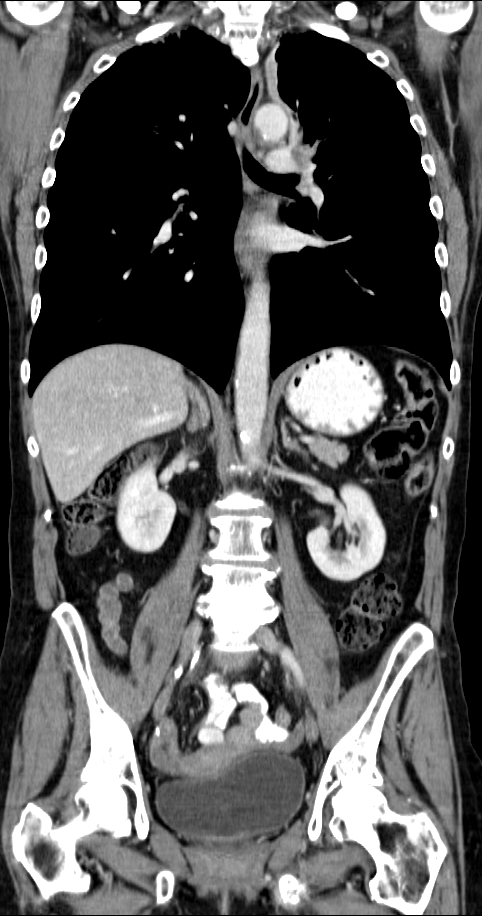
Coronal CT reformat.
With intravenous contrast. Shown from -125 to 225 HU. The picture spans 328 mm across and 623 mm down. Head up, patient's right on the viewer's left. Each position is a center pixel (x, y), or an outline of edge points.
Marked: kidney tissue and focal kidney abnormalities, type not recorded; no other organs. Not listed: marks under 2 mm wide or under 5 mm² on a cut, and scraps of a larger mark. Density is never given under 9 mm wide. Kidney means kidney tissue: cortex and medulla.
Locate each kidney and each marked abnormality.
Right kidney tissue: outline (148, 466) (154, 467) (157, 477) (158, 488) (160, 491) (171, 495) (176, 504) (176, 514) (167, 538) (161, 547) (151, 552) (142, 552) (129, 547) (123, 540) (123, 537) (119, 529) (117, 516) (122, 494) (129, 477) (137, 470) (146, 468). Left kidney tissue: outline (346, 485) (355, 485) (362, 488) (370, 499) (384, 527) (384, 550) (375, 567) (355, 580) (340, 582) (328, 578) (318, 567) (308, 549) (307, 537) (317, 527) (324, 526) (327, 527) (329, 530) (329, 545) (335, 553) (345, 554) (347, 553) (345, 551) (349, 545) (358, 544) (358, 541) (360, 539) (357, 537) (357, 531) (345, 517) (347, 516) (348, 513) (346, 512) (345, 504) (343, 502) (342, 488).
No focal abnormality is marked in either kidney on this image.